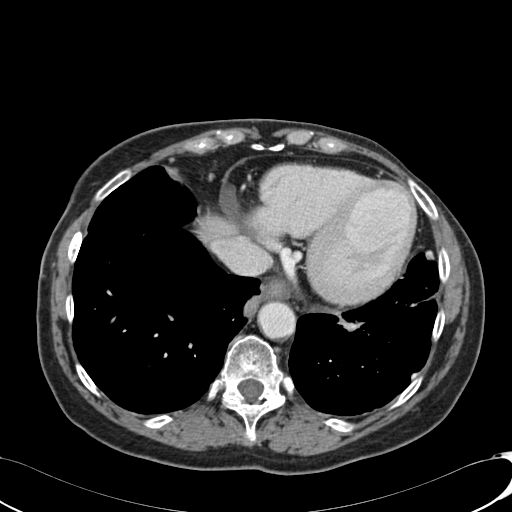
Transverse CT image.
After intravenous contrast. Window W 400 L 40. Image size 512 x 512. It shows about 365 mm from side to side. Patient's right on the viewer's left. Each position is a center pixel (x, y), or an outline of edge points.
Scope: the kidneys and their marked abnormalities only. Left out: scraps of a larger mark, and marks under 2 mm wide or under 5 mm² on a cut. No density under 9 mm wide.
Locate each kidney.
The slice lies above the level of the kidneys, by about 4 cm; no kidney tissue is cut.
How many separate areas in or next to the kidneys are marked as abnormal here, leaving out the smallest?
None.